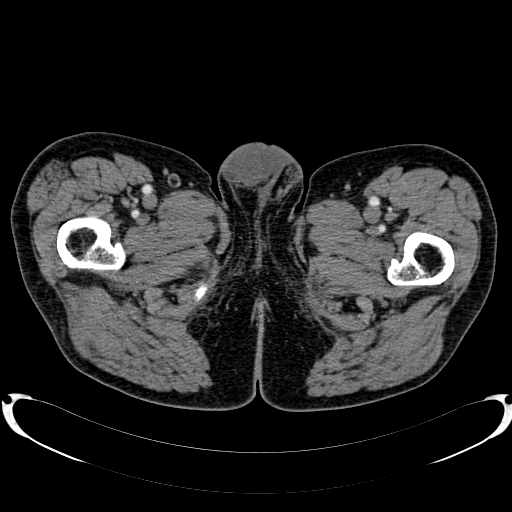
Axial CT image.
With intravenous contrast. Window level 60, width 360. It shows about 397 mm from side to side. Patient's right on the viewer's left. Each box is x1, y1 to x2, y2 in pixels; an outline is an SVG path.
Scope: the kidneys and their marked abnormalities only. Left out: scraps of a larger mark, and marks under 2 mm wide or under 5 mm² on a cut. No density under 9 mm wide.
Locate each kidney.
This slice is about 24 cm below the level of the kidneys and shows no kidney.
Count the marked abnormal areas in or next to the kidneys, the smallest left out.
None.